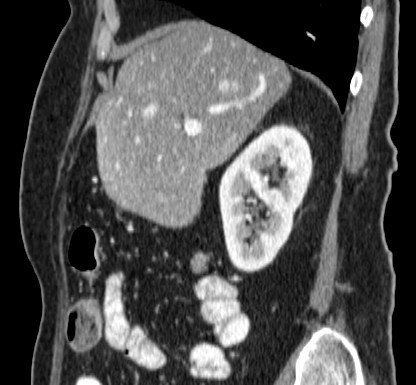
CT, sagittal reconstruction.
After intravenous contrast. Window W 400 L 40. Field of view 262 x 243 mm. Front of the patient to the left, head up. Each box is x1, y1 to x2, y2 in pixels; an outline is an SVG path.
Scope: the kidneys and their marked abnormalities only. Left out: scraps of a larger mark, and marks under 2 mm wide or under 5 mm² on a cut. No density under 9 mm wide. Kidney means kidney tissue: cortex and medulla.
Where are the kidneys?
The right renal parenchyma is at x1=217 y1=124 x2=314 y2=275.
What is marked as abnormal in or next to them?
No focal abnormality is marked in the right kidney on this image.